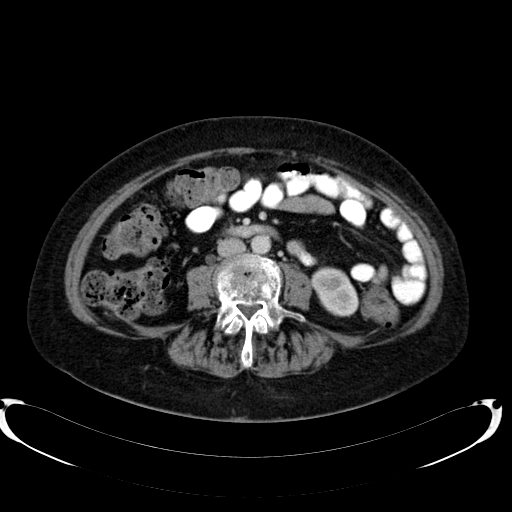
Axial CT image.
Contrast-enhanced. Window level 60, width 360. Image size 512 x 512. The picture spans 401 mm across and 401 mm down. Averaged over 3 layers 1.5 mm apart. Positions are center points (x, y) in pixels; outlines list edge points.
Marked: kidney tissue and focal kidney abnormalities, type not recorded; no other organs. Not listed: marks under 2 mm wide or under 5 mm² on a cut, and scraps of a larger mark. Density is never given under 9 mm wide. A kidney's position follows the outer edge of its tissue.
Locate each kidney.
The right kidney is not seen on this cut. Left kidney tissue: outline (323, 268) (338, 269) (343, 275) (349, 278) (352, 286) (356, 291) (356, 294) (358, 295) (358, 309) (355, 311) (354, 314) (337, 315) (329, 312) (324, 308) (317, 292) (313, 289) (312, 280) (314, 273) (319, 269), at the level of its lower pole.
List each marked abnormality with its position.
The left kidney shows no marked abnormality here.